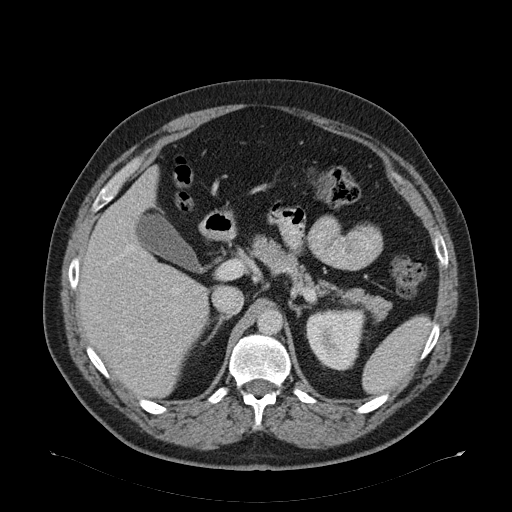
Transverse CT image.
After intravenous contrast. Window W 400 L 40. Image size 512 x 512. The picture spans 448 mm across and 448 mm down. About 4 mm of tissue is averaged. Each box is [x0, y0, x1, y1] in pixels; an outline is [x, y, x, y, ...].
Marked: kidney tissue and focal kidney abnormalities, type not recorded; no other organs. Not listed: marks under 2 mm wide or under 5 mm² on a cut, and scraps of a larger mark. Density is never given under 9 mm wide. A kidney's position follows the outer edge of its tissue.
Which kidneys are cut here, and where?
The right kidney is not seen on this cut. Left kidney tissue: [304, 309, 365, 372]; the slice crosses its upper third.
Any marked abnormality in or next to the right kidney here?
No.
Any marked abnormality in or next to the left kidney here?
No. No focal lesion is recorded in the left kidney on this cut.